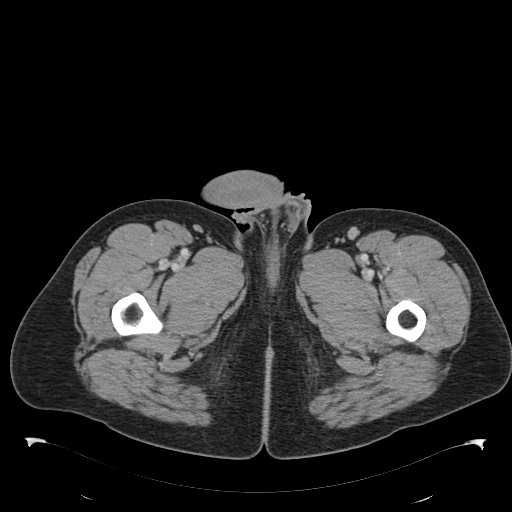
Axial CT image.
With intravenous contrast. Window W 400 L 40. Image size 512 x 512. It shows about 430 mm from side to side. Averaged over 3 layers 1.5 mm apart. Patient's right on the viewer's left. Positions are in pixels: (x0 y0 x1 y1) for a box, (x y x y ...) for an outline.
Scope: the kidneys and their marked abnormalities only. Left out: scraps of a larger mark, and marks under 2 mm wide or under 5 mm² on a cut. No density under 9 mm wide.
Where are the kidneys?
No kidney is on this slice, which lies about 29 cm below the level of the kidneys.
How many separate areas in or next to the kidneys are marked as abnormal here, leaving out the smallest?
None.